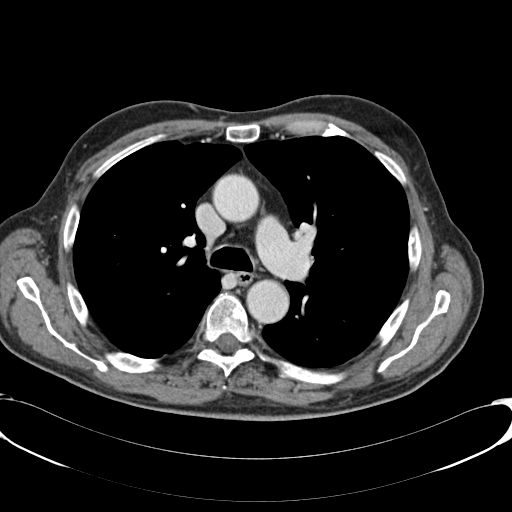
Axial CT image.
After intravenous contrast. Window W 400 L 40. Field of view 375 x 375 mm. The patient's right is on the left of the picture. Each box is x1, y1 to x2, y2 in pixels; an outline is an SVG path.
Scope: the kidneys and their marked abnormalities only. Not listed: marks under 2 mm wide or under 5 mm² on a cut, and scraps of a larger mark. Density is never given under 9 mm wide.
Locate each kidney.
No kidney is on this slice, which lies about 17 cm above the level of the kidneys.
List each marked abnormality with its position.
None.